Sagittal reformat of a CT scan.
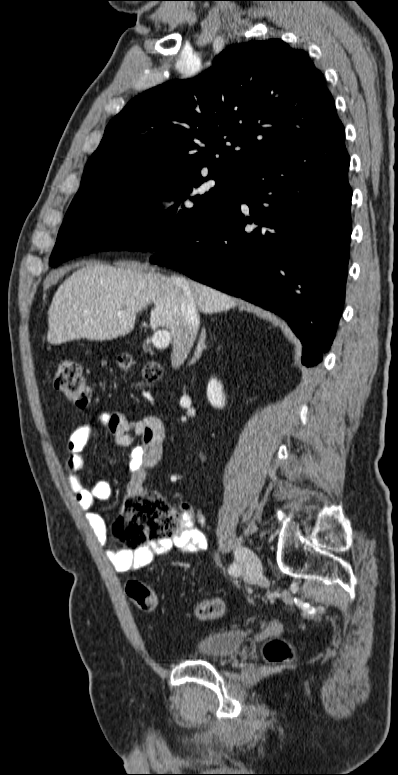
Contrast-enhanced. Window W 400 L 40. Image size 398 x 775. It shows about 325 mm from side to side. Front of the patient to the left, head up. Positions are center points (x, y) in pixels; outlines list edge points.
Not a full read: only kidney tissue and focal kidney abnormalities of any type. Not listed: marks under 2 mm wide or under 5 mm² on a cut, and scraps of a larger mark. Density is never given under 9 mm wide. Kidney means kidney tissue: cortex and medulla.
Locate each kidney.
Right kidney tissue: outline (212, 377) (219, 378) (222, 381) (223, 386) (225, 388) (227, 404) (224, 408) (218, 408) (216, 406) (212, 406) (208, 399) (208, 384) (209, 380).
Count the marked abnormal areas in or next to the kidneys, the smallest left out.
None.
No abnormality is recorded in the right kidney on this cut.